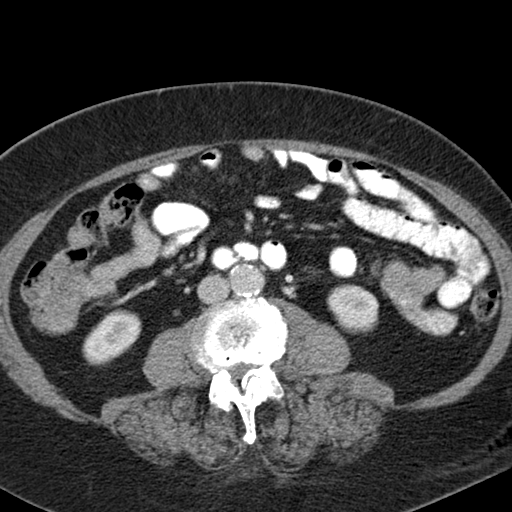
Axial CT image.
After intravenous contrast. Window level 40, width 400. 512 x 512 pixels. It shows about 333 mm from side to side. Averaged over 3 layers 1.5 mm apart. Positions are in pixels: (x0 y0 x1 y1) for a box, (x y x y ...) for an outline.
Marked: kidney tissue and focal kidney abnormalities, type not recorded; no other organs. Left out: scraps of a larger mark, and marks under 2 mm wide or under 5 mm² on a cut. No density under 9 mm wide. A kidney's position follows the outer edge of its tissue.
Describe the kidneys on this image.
The right renal parenchyma is at (83 310 142 365), cut through its lower pole. The left renal parenchyma is at (327 284 380 333); the slice crosses its lower pole.
No focal abnormality is marked in either kidney on this image.